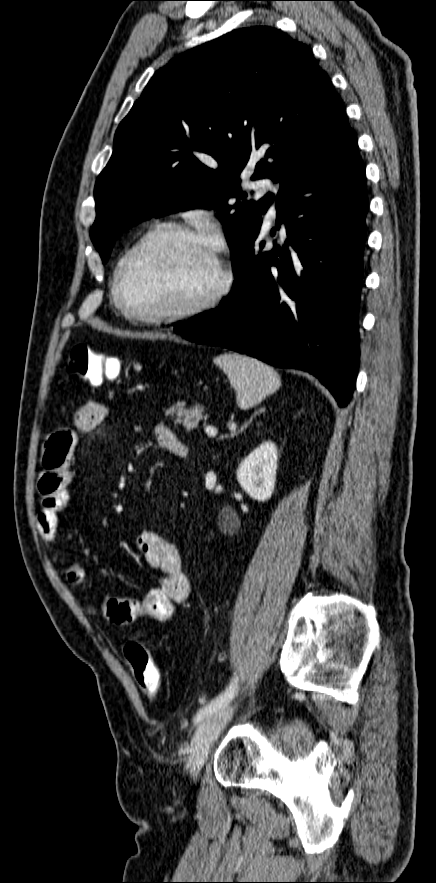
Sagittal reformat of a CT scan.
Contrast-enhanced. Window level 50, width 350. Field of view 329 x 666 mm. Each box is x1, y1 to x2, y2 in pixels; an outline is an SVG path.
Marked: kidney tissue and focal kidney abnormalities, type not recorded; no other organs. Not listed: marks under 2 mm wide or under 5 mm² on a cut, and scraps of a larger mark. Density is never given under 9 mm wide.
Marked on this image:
The left renal parenchyma is at x1=235 y1=442 x2=279 y2=503.
No focal abnormality is marked in the left kidney on this image.